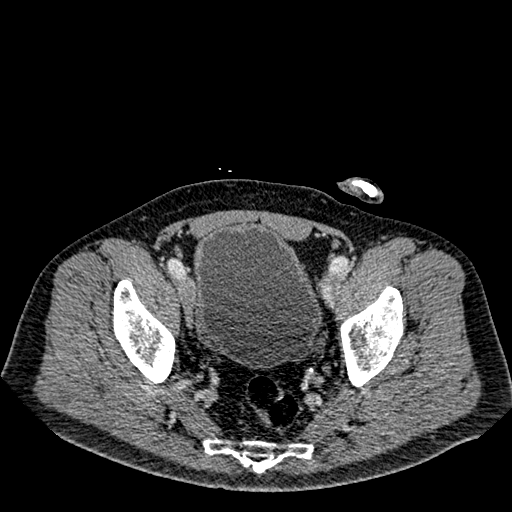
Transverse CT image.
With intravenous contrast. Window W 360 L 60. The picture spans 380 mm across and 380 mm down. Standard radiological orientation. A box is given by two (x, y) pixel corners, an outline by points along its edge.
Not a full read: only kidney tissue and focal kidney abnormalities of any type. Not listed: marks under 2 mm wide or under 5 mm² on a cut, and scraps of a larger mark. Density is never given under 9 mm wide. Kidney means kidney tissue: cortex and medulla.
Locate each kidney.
No kidney is on this slice, which lies roughly 12 cm below the level of the kidney.
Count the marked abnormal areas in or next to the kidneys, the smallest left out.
None.